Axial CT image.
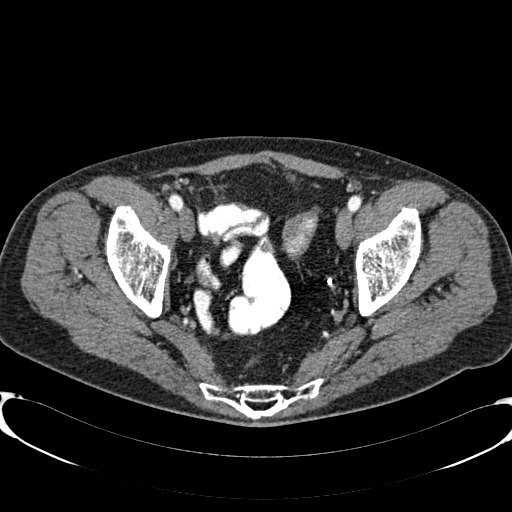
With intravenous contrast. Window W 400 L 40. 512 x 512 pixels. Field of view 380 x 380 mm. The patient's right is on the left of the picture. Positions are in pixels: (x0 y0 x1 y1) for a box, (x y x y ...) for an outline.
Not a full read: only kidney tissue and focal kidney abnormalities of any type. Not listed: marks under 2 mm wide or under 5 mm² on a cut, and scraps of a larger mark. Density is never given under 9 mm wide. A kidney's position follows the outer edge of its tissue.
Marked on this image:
No kidney is on this slice, which lies about 15 cm below the level of the kidneys.